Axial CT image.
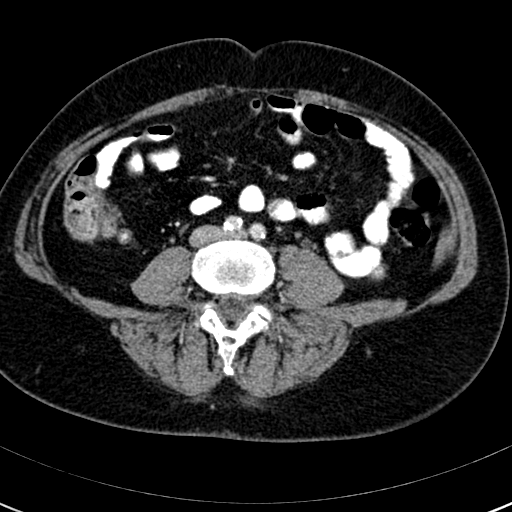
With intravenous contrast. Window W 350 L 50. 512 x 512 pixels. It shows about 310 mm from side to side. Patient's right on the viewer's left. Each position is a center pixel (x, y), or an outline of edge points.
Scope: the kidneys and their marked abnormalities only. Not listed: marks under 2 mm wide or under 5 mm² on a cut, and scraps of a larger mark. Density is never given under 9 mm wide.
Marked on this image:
This slice is about 5 cm below the level of the kidneys and shows no kidney.